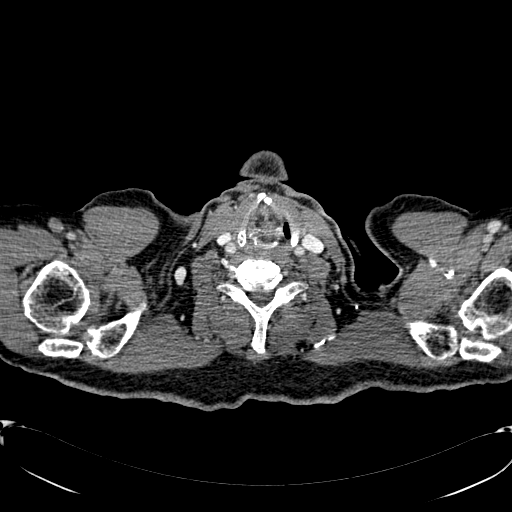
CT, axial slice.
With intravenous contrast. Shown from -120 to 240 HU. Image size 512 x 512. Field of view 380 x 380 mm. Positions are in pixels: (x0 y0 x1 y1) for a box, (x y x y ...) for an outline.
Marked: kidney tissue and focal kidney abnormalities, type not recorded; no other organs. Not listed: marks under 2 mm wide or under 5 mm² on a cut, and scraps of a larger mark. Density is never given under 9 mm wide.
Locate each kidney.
This slice is roughly 29 cm above the level of the kidney and shows no kidney.
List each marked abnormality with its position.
None.